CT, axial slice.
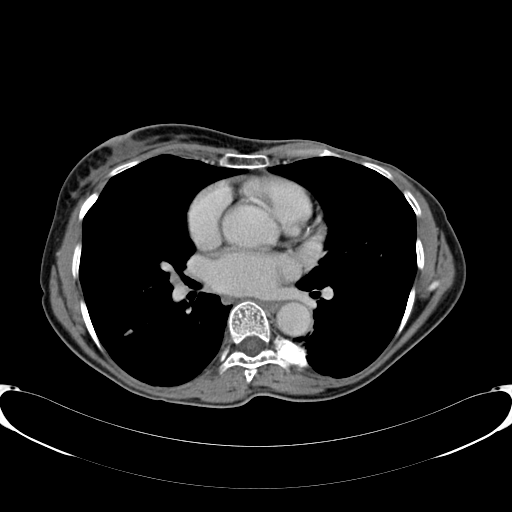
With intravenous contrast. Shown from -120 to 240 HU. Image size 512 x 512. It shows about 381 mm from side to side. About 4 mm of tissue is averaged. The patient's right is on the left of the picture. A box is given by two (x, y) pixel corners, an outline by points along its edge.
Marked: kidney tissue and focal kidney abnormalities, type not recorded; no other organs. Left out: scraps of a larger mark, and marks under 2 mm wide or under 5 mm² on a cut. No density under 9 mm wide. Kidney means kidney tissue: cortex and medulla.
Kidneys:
The slice lies above the level of the kidneys, by about 11 cm; no kidney tissue is cut.